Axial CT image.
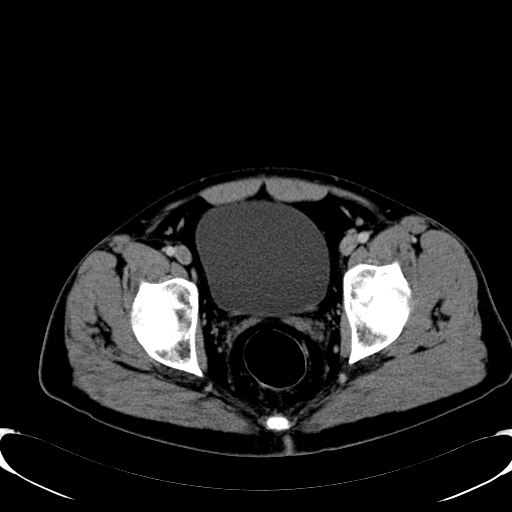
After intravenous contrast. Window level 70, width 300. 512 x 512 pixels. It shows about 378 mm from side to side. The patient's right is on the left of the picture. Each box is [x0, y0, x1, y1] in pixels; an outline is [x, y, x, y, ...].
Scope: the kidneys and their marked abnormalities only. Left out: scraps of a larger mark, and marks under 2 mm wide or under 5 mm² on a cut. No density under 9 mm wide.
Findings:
No kidney is on this slice, which lies about 13 cm below the level of the kidney.